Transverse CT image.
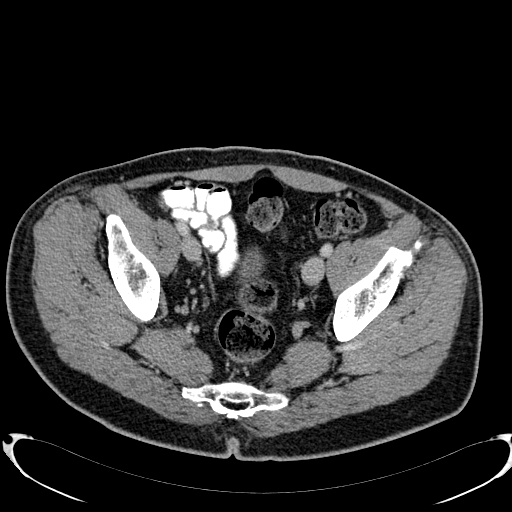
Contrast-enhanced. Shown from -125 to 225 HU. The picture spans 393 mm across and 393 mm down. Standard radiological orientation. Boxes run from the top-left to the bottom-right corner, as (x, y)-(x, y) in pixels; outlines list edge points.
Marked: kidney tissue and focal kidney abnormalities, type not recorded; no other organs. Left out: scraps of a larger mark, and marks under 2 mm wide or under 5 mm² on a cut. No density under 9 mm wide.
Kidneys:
The slice lies below the level of the kidneys, by roughly 12 cm; no kidney tissue is cut.